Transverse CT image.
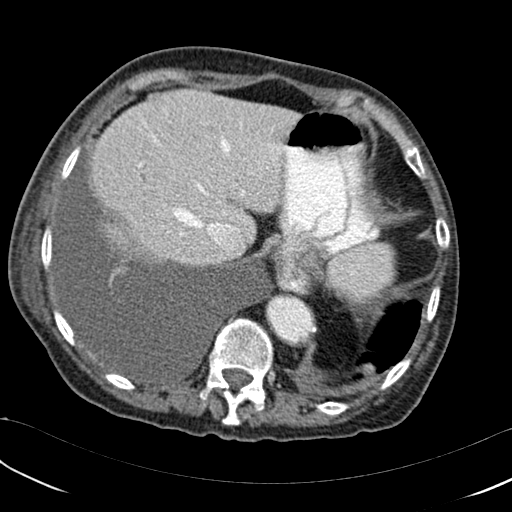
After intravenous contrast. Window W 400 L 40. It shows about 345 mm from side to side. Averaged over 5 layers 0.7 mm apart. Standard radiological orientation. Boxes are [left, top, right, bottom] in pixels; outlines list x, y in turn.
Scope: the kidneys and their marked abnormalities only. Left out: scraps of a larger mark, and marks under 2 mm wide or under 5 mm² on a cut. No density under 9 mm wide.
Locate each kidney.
No kidney is on this slice, which lies less than 3 cm above the level of the kidney.
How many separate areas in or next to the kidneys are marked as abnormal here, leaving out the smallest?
None.